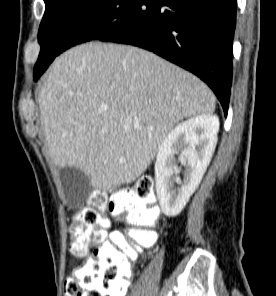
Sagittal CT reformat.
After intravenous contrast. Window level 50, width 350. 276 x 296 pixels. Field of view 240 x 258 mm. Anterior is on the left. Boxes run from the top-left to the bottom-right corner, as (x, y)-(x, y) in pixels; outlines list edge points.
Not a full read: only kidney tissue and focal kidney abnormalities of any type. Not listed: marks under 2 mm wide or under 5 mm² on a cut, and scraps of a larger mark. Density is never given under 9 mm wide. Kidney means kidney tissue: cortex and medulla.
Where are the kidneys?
The right renal parenchyma is at (153, 112)-(222, 219).
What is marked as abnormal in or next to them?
No focal lesion is recorded in the right kidney on this cut.